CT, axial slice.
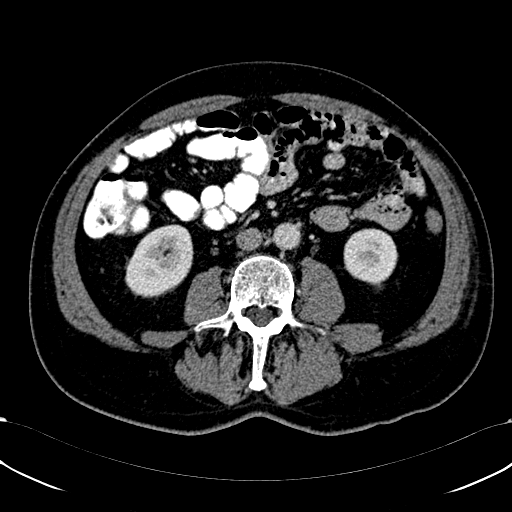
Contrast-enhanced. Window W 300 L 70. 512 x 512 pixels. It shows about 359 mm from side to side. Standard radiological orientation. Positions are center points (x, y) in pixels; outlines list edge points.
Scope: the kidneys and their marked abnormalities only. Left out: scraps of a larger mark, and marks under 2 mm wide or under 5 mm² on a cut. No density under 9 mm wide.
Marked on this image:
Right kidney tissue: outline (168, 225) (178, 225) (179, 227) (183, 227) (190, 234) (194, 250) (193, 261) (191, 262) (190, 270) (188, 271) (188, 274) (185, 276) (184, 280) (177, 287) (175, 287) (173, 290) (166, 292) (160, 297) (143, 297) (142, 295) (135, 294) (128, 287) (126, 280) (128, 262) (133, 256) (135, 248) (143, 240) (143, 238) (146, 237) (150, 232) (156, 230) (157, 228) (167, 227), cut through its lower pole. Left kidney tissue: outline (363, 229) (379, 230) (388, 234) (395, 242) (396, 251) (398, 252) (398, 261) (396, 262) (394, 271) (389, 276) (388, 280) (379, 285) (369, 284) (368, 282) (358, 280) (353, 275) (349, 274) (347, 269) (345, 268) (345, 244) (347, 243) (349, 237) (352, 234); the slice crosses its lower pole.
No lesion is recorded in the left kidney on this cut.